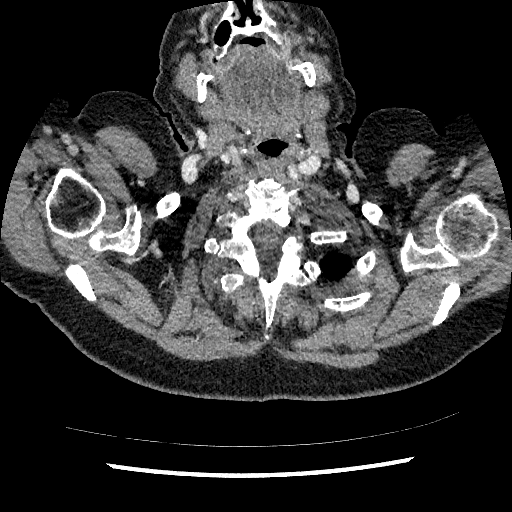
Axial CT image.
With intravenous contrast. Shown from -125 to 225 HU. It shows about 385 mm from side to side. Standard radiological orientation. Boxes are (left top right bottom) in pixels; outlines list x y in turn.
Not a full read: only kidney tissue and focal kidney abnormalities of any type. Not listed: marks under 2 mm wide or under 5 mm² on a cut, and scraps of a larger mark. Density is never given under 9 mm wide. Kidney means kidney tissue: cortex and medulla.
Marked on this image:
This slice is about 21 cm above the level of the kidneys and shows no kidney.